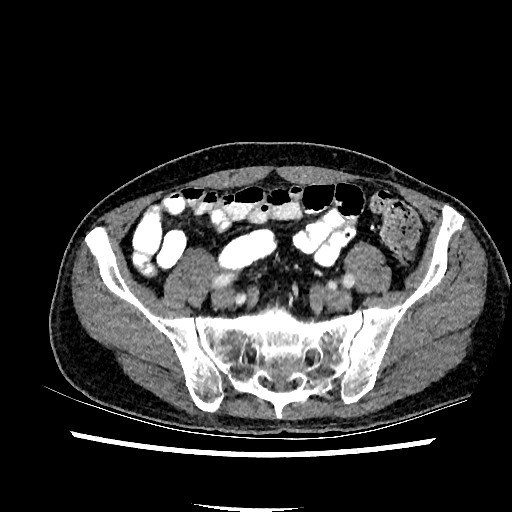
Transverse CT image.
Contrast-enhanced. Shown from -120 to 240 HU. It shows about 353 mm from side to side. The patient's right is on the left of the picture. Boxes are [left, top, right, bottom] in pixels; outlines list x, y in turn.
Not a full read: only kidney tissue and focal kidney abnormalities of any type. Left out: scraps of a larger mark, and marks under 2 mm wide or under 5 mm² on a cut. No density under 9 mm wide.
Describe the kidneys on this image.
No kidney is on this slice, which lies roughly 9 cm below the level of the kidneys.